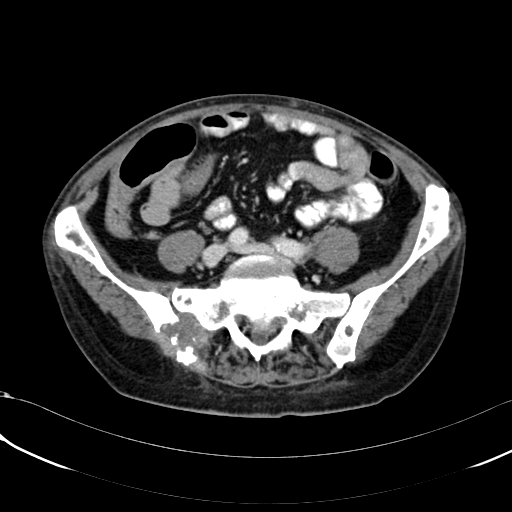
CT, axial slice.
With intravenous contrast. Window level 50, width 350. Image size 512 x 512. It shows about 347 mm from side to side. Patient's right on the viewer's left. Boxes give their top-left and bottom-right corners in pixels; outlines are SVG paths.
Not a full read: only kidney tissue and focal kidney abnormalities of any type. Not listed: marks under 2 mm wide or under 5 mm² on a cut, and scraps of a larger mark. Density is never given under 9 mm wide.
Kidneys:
This slice is about 4 cm below the level of the kidneys and shows no kidney.